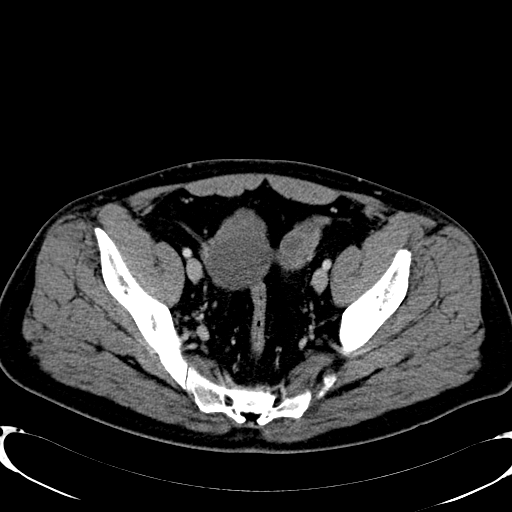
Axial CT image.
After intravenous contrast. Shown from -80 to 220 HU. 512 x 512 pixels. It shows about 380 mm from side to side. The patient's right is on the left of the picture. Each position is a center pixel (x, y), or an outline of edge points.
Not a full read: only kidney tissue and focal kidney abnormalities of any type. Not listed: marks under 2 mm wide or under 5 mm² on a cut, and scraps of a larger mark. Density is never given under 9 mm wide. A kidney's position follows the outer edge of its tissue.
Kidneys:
The slice lies below the level of the kidneys, by about 17 cm; no kidney tissue is cut.